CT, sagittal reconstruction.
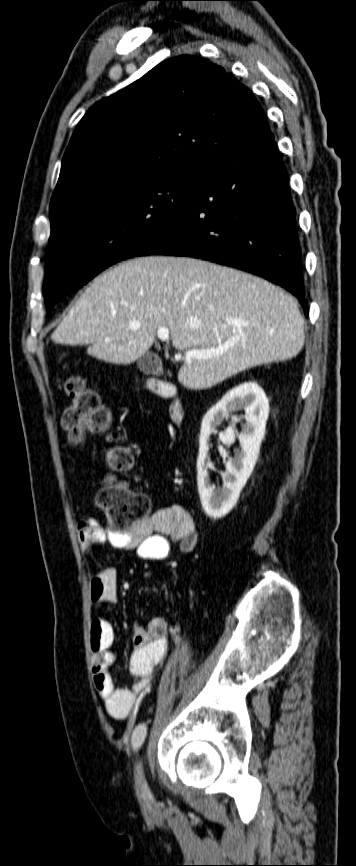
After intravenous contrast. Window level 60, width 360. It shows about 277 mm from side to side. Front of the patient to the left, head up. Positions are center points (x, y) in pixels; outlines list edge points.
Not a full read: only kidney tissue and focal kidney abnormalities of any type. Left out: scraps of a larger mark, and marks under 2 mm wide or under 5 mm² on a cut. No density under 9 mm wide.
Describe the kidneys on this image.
Right kidney tissue: outline (244, 382) (255, 382) (257, 384) (260, 384) (269, 401) (269, 415) (266, 422) (266, 432) (261, 443) (261, 455) (258, 458) (254, 466) (255, 469) (247, 480) (236, 505) (222, 519) (212, 519) (208, 517) (203, 511) (197, 490) (197, 457) (201, 425) (203, 417) (207, 411) (228, 390).
The right kidney shows no marked abnormality here.